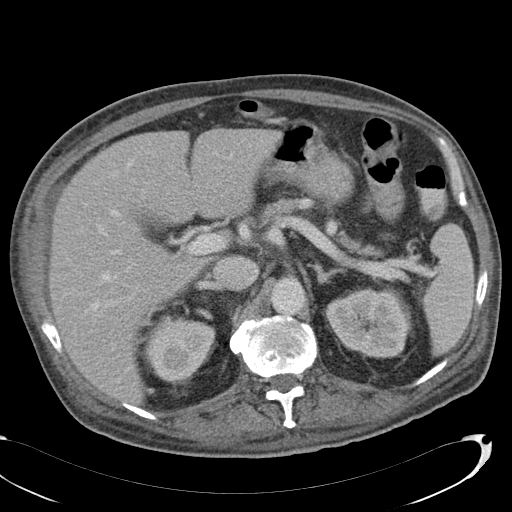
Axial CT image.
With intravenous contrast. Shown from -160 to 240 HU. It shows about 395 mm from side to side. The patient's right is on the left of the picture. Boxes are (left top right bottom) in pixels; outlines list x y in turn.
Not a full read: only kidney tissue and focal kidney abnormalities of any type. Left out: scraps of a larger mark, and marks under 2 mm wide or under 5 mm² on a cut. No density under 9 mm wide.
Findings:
The right renal parenchyma is at (143 314 217 384). Left kidney (323 287 412 360), cut through its upper pole.
Focal lesion of the right kidney, anterior part, 7 x 6 mm, at (169 313 179 323).
The left kidney shows no marked focal lesion here.